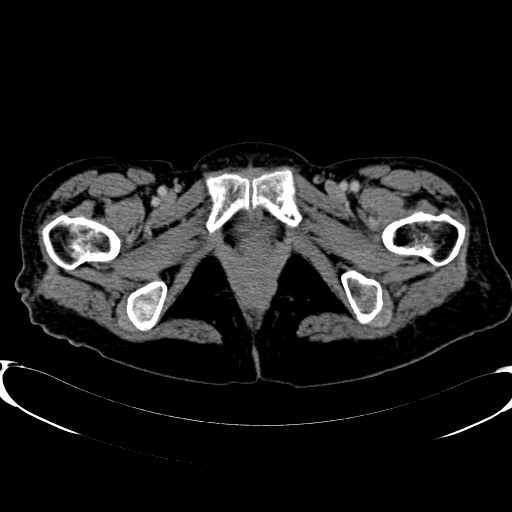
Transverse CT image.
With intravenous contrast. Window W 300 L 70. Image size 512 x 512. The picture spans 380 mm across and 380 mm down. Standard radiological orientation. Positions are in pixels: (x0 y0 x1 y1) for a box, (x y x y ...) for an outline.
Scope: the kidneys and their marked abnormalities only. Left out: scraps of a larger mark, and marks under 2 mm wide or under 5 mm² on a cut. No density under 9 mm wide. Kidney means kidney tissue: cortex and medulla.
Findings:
No kidney is on this slice, which lies roughly 18 cm below the level of the kidneys.